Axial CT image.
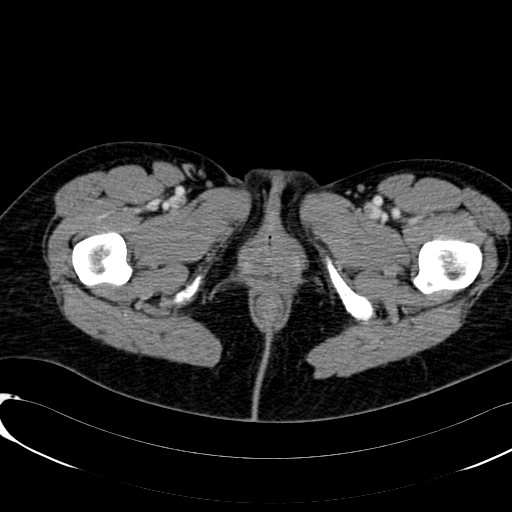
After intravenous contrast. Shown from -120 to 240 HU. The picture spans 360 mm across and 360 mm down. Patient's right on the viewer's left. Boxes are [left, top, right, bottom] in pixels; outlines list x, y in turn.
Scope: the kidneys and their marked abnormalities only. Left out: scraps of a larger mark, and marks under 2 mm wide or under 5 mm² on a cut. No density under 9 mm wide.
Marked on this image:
The slice lies below the level of the kidneys, by about 22 cm; no kidney tissue is cut.